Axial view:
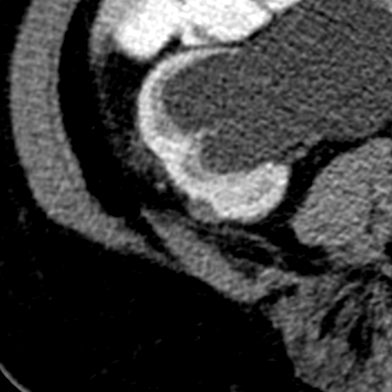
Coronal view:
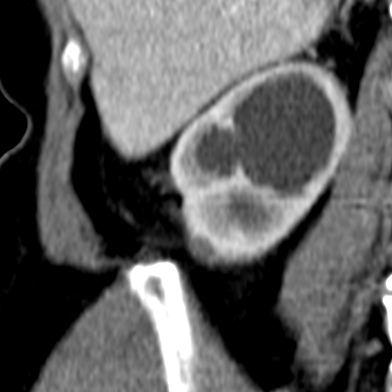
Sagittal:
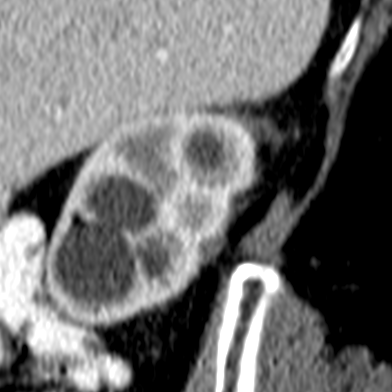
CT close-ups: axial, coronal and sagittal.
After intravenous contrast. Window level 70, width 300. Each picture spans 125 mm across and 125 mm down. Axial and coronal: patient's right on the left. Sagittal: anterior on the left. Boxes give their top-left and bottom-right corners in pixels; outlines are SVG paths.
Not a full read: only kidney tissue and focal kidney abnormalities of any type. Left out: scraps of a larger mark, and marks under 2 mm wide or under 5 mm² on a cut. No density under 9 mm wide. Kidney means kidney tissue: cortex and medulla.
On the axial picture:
Right kidney tissue: outline M200 49H217L219 53H211L193 62L173 84L169 93V119L177 129L188 136L197 138L202 159L214 171L220 174H247L268 167H282L284 169L285 177L282 184L285 192L282 198L266 214L249 221H222L213 211V206L208 201L202 198L187 200L186 195L171 180L169 174L155 155L147 151L140 133V89L142 87V81L145 82L158 67L169 62L171 56L178 55L179 51H198Z.
- Abnormality of the right kidney, posterior part, 1.2 x 0.6 cm, outline M195 198H203L205 200L209 201L213 205V210L220 217V220L218 222L215 221H204L187 212V201L192 200Z.
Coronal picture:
Right kidney tissue: outline M294 65L314 66L328 73L335 81L345 87V99L352 120L350 139L341 155H334L336 145L330 136L332 130V108L323 97L320 89L312 86L306 79L290 77L283 81L273 82L255 91L236 112V123L233 132L212 134L200 150L198 155L200 159L206 165L226 174L241 171L247 177L249 181L248 187L252 190H297L320 170H328L334 173L323 187L318 198L311 203L295 230L273 246L266 254L234 264L219 261L216 259L212 245L205 238L195 235L188 224L182 209L177 178L170 160L171 153L178 145L180 135L184 130L240 82L249 81L262 72L270 71L277 67Z.
- 1.2 x 0.7 cm abnormality of the right kidney, lateral part, outline M190 235L205 237L212 243L216 252L214 264L203 265L200 264L192 257L188 250V244L187 243V239Z.
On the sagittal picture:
Right kidney tissue: outline M209 113L227 114L245 121L247 124L248 131L254 139L255 146L253 179L249 188L243 191L238 197L237 203L220 231L214 237L207 238L201 243V262L196 273L190 278L187 287L182 292L172 294L163 302L147 308L122 322L93 325L75 321L63 311L59 301L49 291L47 284V252L51 245V234L58 225L73 187L84 169L85 164L91 158V154L101 142L129 126L167 115H201Z.
- Abnormality of the right kidney, posterior part, 1.1 x 0.7 cm, outline M218 235H221L225 238L224 245L220 249L219 254L214 262L211 265H203L201 263V254L199 249L200 243L205 238L213 237Z.
Axial x1=185 y1=196 x2=222 y2=224, coronal x1=185 y1=233 x2=218 y2=267 and sagittal x1=197 y1=233 x2=227 y2=267 show the same abnormality: right kidney, transverse 10 mm, AP 8 mm, craniocaudal 10 mm.